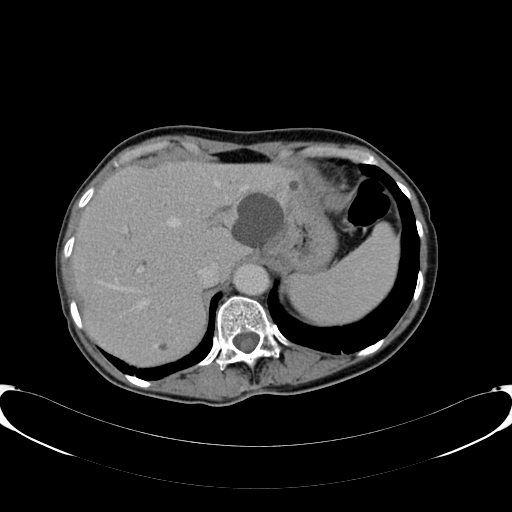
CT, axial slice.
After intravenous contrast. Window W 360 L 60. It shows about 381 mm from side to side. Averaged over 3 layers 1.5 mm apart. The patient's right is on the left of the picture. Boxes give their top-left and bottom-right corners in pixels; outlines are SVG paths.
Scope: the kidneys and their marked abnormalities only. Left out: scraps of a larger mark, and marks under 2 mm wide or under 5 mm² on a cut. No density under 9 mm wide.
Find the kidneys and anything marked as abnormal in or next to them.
No kidney is on this slice, which lies less than 3 cm above the level of the kidneys.